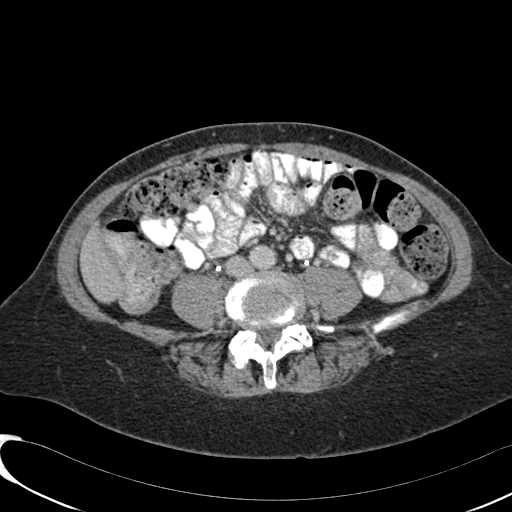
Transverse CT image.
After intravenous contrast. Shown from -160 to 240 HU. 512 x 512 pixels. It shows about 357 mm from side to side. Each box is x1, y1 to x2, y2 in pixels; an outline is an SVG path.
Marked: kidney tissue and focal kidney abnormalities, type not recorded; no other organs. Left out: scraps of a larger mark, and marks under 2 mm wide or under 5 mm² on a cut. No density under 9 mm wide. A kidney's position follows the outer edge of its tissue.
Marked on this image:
This slice is less than 3 cm below the level of the kidneys and shows no kidney.